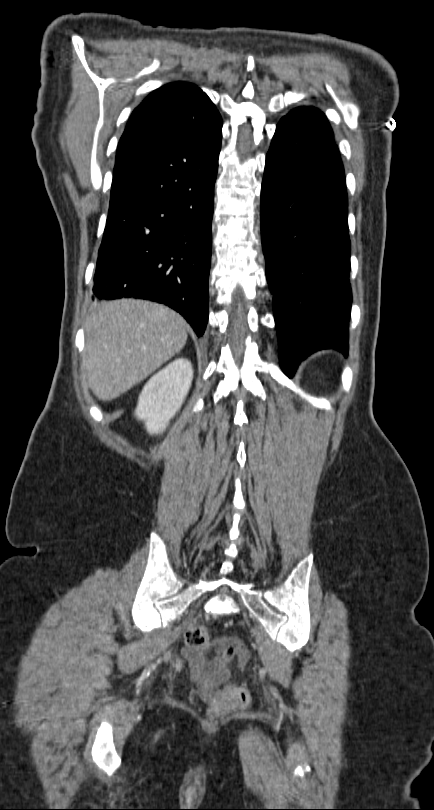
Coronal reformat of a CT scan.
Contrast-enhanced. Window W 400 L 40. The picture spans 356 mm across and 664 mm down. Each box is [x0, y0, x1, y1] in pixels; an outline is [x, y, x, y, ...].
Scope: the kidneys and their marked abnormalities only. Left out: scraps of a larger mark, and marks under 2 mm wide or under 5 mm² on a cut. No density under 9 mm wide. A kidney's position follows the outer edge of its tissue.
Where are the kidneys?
Right kidney [136, 356, 196, 435]. No left kidney on this image.
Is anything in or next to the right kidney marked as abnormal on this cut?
No. No focal abnormality is marked in the right kidney on this image.
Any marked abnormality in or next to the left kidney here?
No.